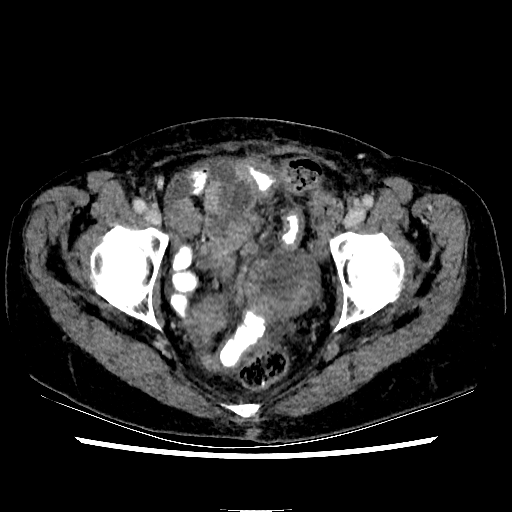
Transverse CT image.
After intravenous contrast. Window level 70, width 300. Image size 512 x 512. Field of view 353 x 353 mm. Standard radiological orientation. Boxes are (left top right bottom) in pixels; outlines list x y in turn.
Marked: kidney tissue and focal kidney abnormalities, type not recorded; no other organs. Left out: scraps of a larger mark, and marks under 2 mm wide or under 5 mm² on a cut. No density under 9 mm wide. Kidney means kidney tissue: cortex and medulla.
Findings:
The slice lies below the level of the kidneys, by roughly 14 cm; no kidney tissue is cut.